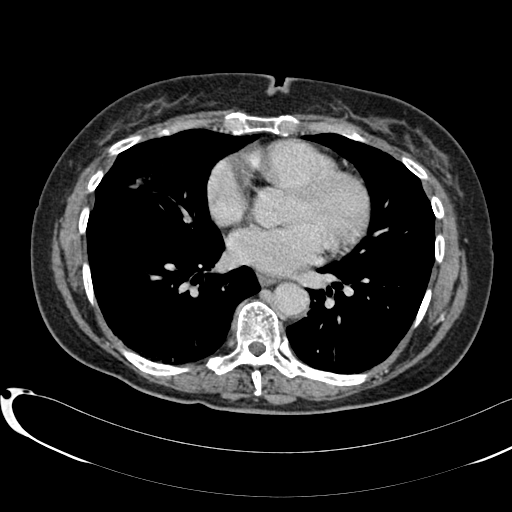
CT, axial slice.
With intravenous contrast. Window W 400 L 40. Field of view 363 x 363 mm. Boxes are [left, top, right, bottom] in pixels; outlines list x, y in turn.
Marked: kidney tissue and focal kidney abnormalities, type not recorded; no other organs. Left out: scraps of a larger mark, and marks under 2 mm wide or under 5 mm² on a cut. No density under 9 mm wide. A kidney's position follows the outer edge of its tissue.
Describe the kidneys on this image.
No kidney is on this slice, which lies roughly 11 cm above the level of the kidneys.